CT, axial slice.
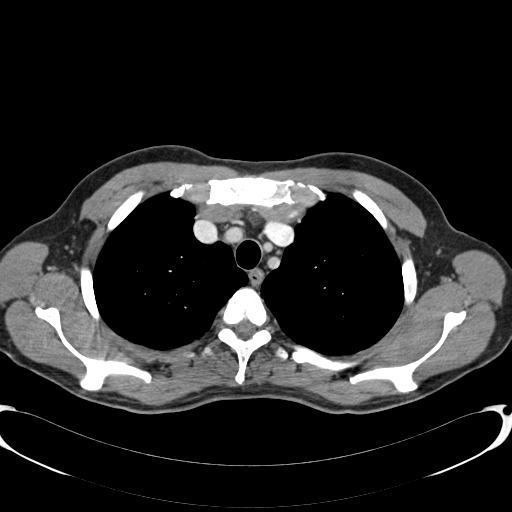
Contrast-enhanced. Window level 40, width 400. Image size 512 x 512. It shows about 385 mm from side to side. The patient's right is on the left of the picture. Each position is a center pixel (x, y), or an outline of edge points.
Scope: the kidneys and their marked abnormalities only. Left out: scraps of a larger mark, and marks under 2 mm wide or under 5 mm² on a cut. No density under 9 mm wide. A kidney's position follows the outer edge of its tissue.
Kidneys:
The slice lies above the level of the kidneys, by roughly 27 cm; no kidney tissue is cut.